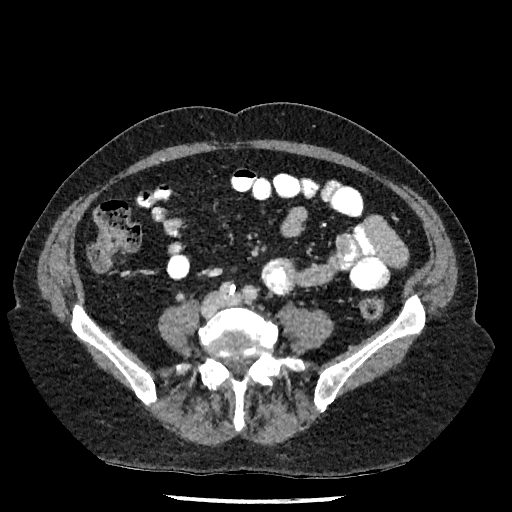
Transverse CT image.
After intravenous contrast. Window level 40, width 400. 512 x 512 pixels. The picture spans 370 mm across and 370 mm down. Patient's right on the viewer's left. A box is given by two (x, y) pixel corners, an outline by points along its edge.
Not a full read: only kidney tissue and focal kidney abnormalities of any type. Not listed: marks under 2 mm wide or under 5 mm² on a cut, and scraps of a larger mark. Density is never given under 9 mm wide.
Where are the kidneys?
The slice lies below the level of the kidneys, by less than 3 cm; no kidney tissue is cut.
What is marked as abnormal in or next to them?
None.